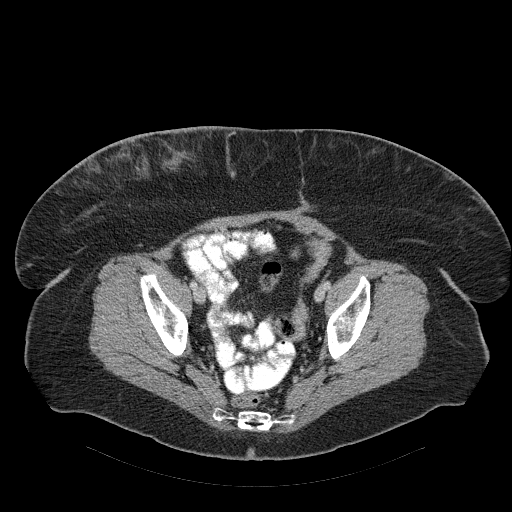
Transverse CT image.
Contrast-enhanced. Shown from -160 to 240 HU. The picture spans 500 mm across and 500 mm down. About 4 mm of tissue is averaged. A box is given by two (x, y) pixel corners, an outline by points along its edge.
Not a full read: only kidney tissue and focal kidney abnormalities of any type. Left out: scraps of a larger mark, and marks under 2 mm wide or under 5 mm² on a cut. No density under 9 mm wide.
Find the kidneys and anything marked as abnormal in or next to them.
This slice is roughly 16 cm below the level of the kidneys and shows no kidney.